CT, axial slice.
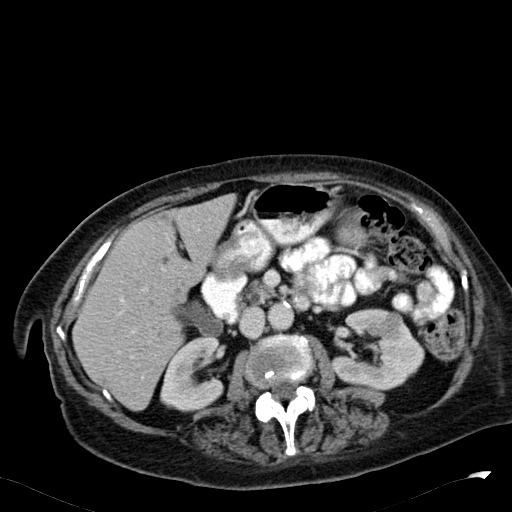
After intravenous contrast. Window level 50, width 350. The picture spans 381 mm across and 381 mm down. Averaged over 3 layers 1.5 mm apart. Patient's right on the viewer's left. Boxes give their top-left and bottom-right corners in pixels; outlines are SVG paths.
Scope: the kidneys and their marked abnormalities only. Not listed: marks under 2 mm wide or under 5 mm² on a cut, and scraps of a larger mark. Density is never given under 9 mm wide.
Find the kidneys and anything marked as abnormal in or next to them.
Right kidney x1=159 y1=334 x2=226 y2=414, at the level of its middle third. Left kidney tissue: outline M371 309H382L389 312L390 314L387 316V318L395 324L402 322L423 351V361L419 368L414 373L411 374L403 383L391 389H377L362 384L347 383L338 376L334 369V361L339 357L350 358L357 362L367 363L372 367L378 368L383 365L382 355L385 350L380 346L381 338L378 336H371L365 332H359L347 324V318L349 315L359 312V310Z, at the level of its middle third.
| Finding and side | Description | Size on this cut | Attenuation | Position |
|---|---|---|---|---|
| abnormality, left kidney | anterior part | 11 by 8 mm | - | x1=386 y1=312 x2=403 y2=325 |
No abnormality is recorded in the right kidney on this cut.